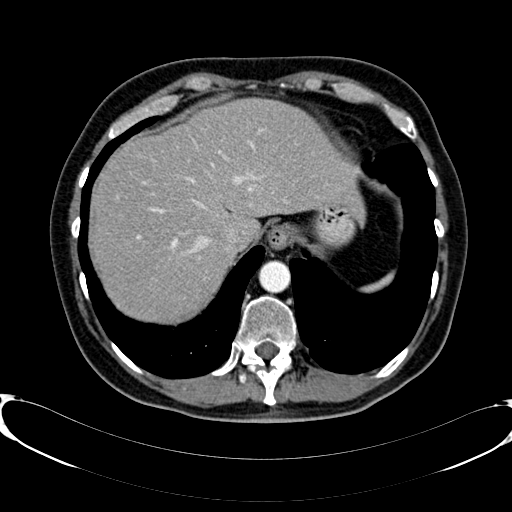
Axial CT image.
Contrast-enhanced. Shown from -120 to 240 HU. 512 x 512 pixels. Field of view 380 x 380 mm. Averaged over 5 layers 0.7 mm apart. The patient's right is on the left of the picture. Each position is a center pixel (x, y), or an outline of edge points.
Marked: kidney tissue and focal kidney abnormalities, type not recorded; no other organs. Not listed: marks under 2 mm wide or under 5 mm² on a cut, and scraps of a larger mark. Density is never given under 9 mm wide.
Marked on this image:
This slice is about 6 cm above the level of the kidneys and shows no kidney.